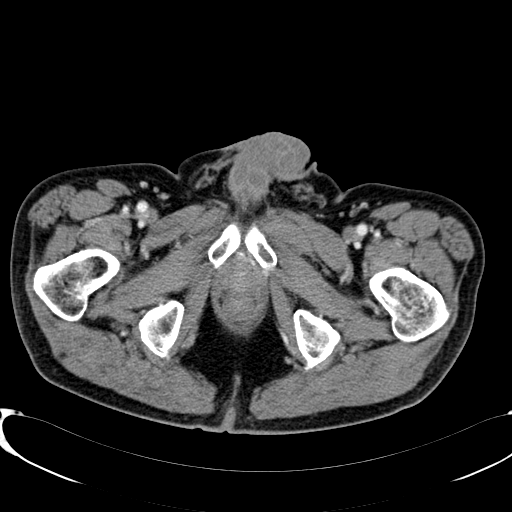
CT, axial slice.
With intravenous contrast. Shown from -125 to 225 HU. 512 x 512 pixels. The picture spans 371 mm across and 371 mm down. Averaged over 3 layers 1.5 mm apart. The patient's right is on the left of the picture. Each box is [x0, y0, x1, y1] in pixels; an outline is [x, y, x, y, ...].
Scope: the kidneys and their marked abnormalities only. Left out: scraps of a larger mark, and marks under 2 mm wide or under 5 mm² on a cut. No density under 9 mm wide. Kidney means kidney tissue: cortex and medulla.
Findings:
The slice lies below the level of the kidneys, by roughly 21 cm; no kidney tissue is cut.